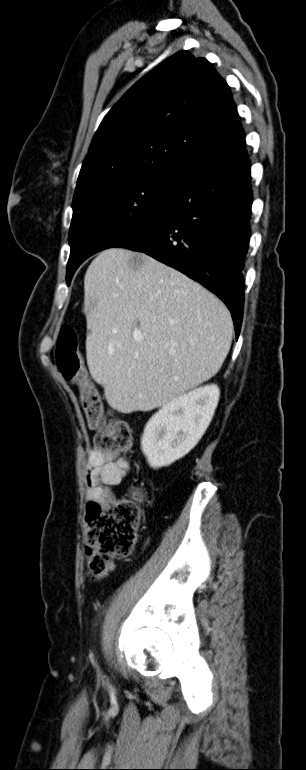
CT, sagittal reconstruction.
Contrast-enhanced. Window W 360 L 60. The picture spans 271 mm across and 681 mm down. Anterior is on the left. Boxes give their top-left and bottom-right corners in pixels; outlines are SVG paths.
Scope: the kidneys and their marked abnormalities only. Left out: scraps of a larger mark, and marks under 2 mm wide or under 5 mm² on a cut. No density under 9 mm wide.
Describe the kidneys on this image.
Right kidney tissue: outline M207 384L217 385L220 389V398L217 403L214 415L197 444L187 454L171 464L162 467H152L147 461L142 449V437L147 422L165 403L191 390Z.
No focal abnormality is marked in the right kidney on this image.